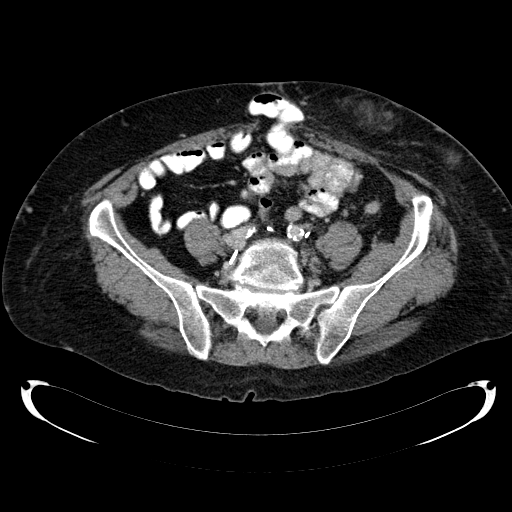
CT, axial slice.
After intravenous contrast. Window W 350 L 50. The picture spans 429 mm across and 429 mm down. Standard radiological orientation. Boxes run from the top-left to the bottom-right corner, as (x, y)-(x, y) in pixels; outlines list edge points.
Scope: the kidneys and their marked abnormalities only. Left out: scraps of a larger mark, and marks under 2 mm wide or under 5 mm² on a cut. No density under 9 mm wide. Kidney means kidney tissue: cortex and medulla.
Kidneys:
The slice lies below the level of the kidney, by roughly 7 cm; no kidney tissue is cut.